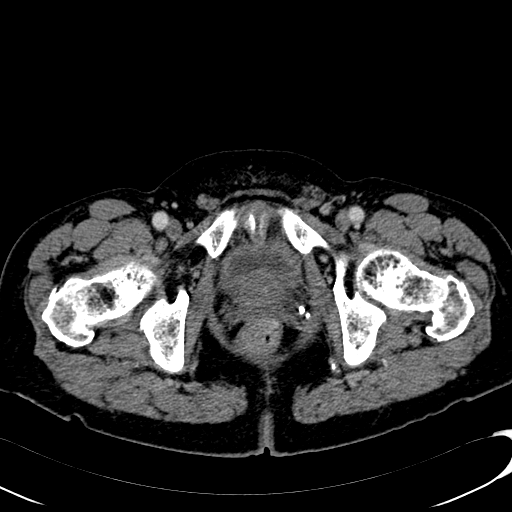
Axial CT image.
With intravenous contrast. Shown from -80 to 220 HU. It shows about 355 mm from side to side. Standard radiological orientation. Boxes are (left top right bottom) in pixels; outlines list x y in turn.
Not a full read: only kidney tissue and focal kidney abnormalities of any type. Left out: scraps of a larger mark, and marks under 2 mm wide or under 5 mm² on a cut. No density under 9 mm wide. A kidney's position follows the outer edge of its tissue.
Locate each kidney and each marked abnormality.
This slice is about 18 cm below the level of the kidneys and shows no kidney.